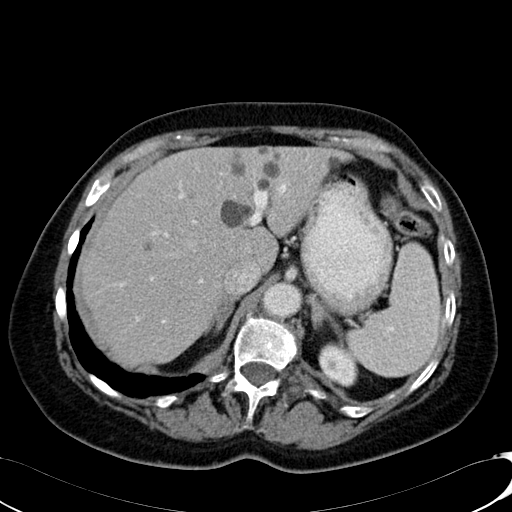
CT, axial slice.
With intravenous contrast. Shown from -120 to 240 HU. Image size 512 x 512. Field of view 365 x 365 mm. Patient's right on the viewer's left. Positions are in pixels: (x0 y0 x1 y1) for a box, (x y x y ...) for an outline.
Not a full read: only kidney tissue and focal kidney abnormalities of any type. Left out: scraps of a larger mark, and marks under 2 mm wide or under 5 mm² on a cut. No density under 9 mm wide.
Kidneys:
No right kidney on this image. Left kidney (318 343 358 388), cut through its upper pole.
The left kidney shows no marked focal lesion here.